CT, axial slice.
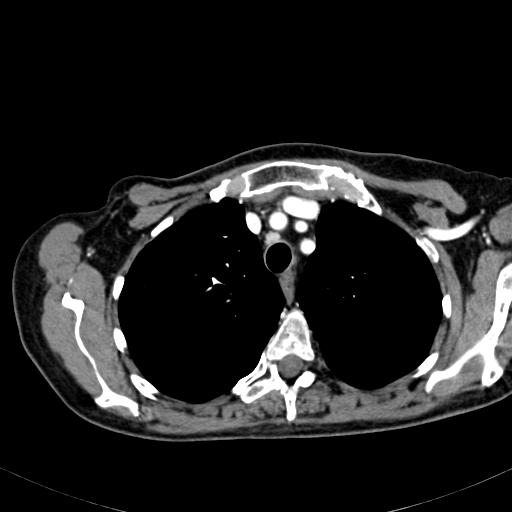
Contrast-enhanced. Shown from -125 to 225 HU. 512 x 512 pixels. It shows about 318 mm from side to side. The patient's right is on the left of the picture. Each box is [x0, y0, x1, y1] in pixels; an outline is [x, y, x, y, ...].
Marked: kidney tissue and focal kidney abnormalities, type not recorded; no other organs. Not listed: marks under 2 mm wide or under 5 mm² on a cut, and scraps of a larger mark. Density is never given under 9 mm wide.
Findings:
No kidney is on this slice, which lies roughly 20 cm above the level of the kidneys.